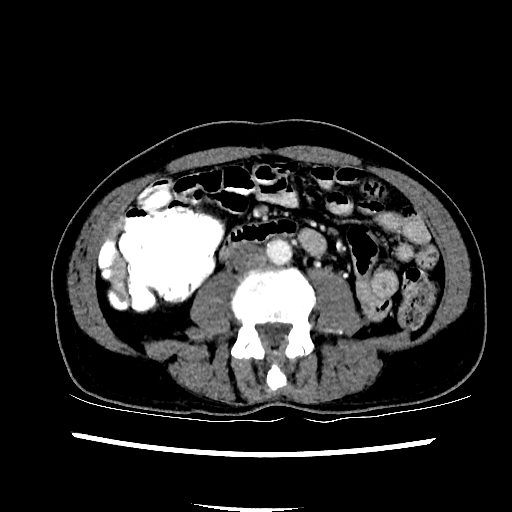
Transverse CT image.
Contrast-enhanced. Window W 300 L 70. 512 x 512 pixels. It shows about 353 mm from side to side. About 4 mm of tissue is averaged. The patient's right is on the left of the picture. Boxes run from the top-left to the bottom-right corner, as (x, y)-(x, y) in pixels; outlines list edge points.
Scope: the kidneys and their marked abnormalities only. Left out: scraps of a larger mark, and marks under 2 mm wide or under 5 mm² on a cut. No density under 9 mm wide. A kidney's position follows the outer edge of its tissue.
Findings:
This slice is less than 3 cm below the level of the kidneys and shows no kidney.